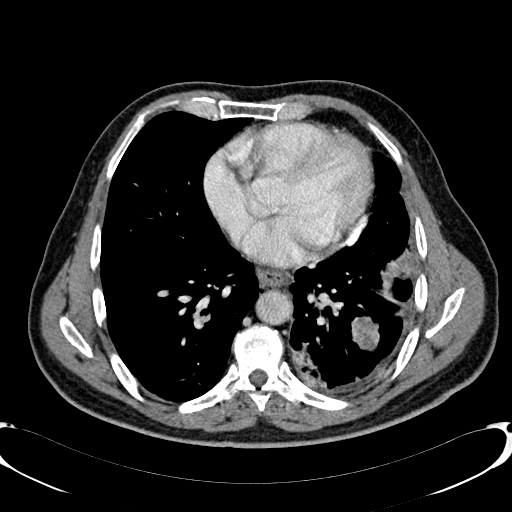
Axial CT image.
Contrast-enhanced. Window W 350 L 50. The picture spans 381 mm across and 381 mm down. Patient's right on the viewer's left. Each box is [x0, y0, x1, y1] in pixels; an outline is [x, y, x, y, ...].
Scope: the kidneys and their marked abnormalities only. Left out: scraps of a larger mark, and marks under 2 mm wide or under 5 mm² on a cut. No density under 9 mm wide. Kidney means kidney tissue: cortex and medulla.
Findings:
No kidney is on this slice, which lies about 12 cm above the level of the kidneys.